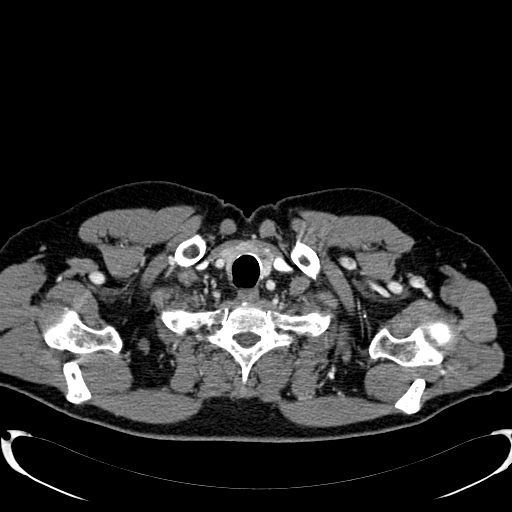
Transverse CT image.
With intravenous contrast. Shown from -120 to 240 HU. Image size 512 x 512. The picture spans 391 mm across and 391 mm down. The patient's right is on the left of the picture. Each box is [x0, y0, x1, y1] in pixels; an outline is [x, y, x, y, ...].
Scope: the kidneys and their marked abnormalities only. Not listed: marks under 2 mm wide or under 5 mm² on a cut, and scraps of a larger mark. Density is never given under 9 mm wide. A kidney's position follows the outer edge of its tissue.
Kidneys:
This slice is roughly 31 cm above the level of the kidney and shows no kidney.